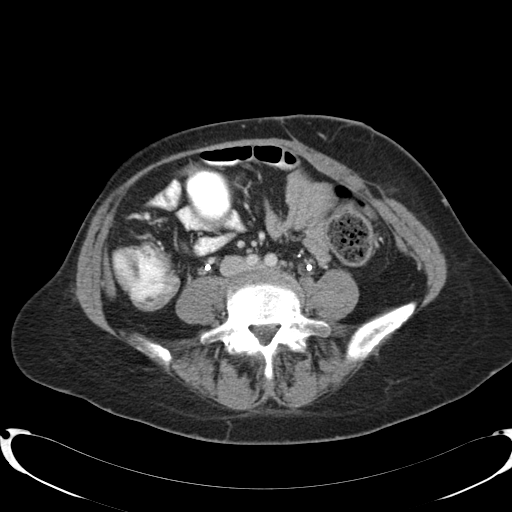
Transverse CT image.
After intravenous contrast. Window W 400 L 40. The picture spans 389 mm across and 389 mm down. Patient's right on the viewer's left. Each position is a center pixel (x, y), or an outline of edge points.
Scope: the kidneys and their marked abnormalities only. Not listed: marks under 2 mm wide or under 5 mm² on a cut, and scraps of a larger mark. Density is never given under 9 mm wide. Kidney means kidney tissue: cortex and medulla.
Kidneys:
The slice lies below the level of the kidneys, by roughly 4 cm; no kidney tissue is cut.